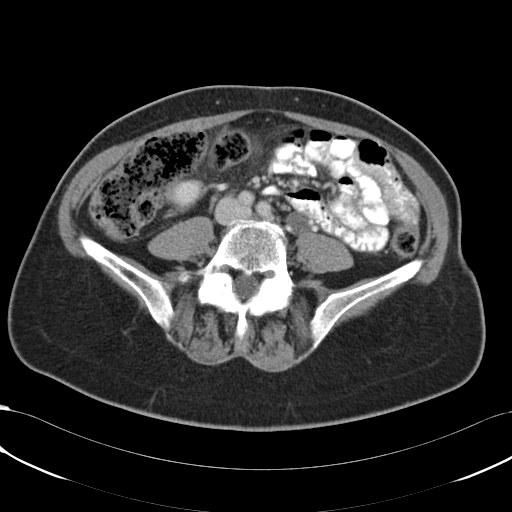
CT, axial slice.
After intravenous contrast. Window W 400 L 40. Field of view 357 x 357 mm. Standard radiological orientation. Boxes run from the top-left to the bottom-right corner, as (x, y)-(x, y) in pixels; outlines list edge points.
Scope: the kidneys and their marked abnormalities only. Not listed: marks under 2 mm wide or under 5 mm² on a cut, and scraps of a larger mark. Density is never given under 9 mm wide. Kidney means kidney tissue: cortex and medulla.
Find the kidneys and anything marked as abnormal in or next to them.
The right renal parenchyma is at (172, 179)-(204, 207), cut through its lower pole. No left kidney on this image.
No focal abnormality is recorded in the right kidney on this cut.